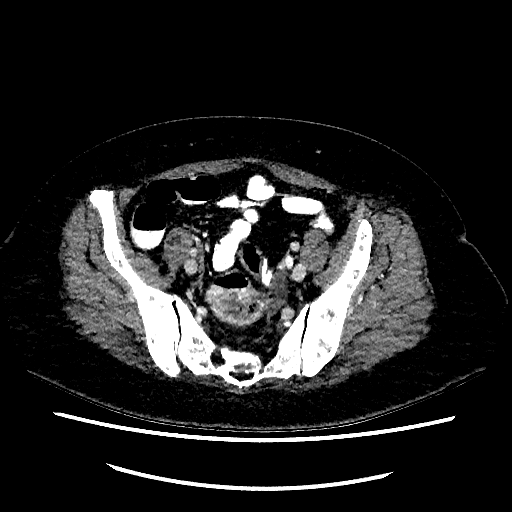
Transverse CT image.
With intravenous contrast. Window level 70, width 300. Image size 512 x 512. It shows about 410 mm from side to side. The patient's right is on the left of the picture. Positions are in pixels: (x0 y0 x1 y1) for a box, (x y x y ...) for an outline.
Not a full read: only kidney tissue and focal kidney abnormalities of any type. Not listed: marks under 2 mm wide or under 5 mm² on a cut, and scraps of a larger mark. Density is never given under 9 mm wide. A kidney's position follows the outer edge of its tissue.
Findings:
The slice lies below the level of the kidneys, by roughly 6 cm; no kidney tissue is cut.